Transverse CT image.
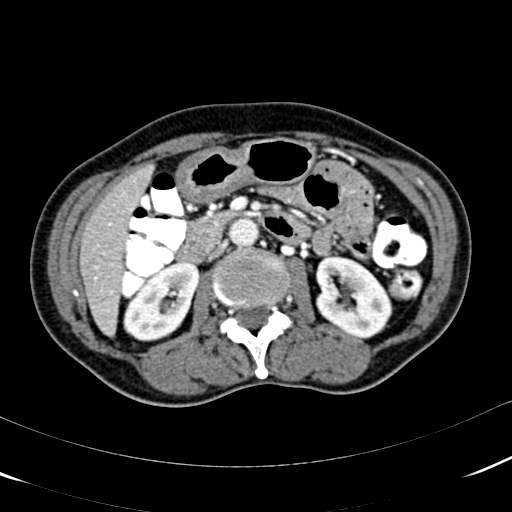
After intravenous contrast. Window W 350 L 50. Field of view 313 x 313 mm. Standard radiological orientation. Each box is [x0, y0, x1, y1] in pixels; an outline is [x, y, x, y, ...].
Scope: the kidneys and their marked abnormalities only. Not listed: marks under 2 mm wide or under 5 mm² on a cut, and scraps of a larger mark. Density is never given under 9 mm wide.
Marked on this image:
Right kidney tissue: outline [178, 263, 190, 263, 196, 268, 196, 270, 199, 273, 198, 286, 195, 289, 195, 293, 191, 298, 190, 308, 188, 309, 186, 316, 181, 324, 167, 336, 164, 336, 159, 340, 139, 340, 127, 330, 127, 327, 125, 325, 125, 316, 127, 314, 128, 306, 141, 290, 150, 284, 151, 281, 161, 274, 158, 273, 168, 268, 166, 267], cut through its lower pole. Left kidney tissue: outline [329, 257, 347, 258, 348, 260, 352, 260, 353, 262, 362, 265, 372, 275, 375, 276, 378, 282, 380, 283, 381, 287, 383, 288, 384, 292, 388, 296, 389, 302, 391, 303, 391, 314, 389, 315, 388, 321, 386, 322, 383, 329, 380, 332, 377, 332, 375, 335, 372, 335, 368, 339, 360, 339, 356, 335, 347, 332, 343, 327, 340, 327, 338, 324, 334, 324, 333, 322, 329, 321, 328, 319, 322, 316, 321, 312, 317, 308, 317, 298, 321, 293, 321, 287, 319, 286, 319, 282, 317, 281, 317, 268, 319, 267, 319, 263, 324, 258]; the slice crosses its lower pole.
No focal abnormality is recorded in the left kidney on this cut.